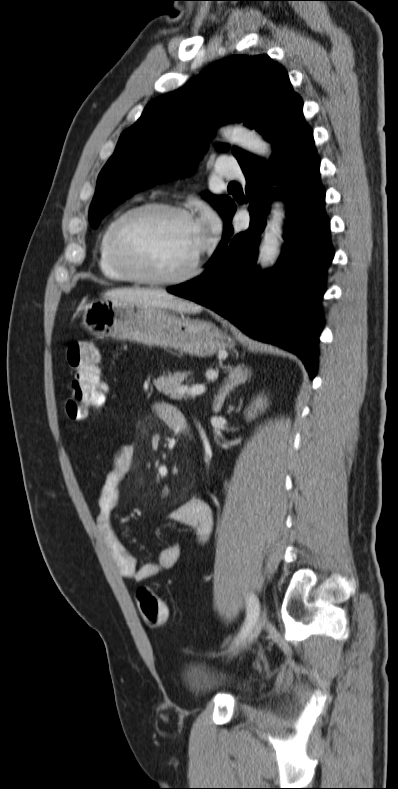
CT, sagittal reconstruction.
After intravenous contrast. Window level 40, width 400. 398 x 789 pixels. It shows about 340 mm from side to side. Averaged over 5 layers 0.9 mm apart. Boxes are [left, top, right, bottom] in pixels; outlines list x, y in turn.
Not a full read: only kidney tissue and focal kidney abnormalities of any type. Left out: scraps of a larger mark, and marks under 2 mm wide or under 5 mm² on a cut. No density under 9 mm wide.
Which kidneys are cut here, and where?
The left renal parenchyma is at [244, 396, 268, 420].
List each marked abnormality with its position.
No focal abnormality is marked in the left kidney on this image.